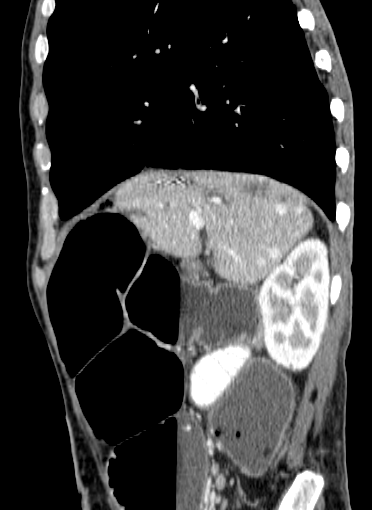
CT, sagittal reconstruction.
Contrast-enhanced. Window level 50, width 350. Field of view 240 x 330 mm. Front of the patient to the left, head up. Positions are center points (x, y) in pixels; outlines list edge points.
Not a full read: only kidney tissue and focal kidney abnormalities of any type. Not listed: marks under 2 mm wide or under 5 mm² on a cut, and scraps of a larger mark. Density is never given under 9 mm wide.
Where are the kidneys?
Right kidney tissue: outline (305, 241) (321, 241) (327, 249) (329, 290) (325, 326) (323, 329) (322, 336) (318, 342) (319, 345) (316, 353) (305, 367) (302, 369) (294, 369) (292, 367) (287, 367) (277, 362) (272, 357) (270, 357) (269, 349) (267, 346) (267, 340) (263, 329) (263, 312) (260, 295) (263, 286) (271, 274) (284, 261) (291, 251) (297, 248) (300, 244).
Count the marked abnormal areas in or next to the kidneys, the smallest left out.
None.
No focal abnormality is recorded in the right kidney on this cut.